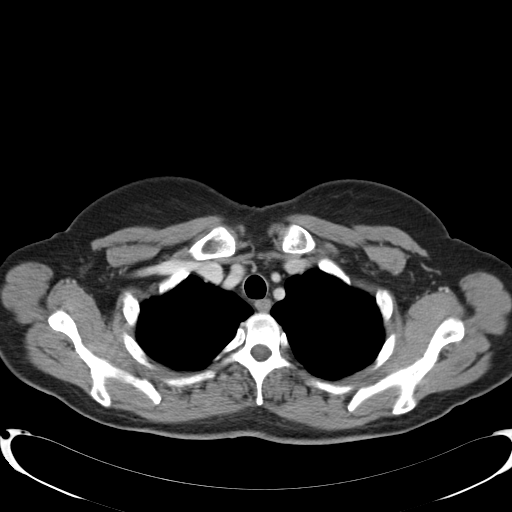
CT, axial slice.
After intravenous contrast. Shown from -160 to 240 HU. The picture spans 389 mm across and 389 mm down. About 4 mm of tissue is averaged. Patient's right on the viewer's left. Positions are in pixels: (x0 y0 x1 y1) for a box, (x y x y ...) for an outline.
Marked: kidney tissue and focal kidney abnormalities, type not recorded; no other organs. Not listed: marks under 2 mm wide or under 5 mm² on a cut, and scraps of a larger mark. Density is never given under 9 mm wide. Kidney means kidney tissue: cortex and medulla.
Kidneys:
This slice is roughly 22 cm above the level of the kidneys and shows no kidney.